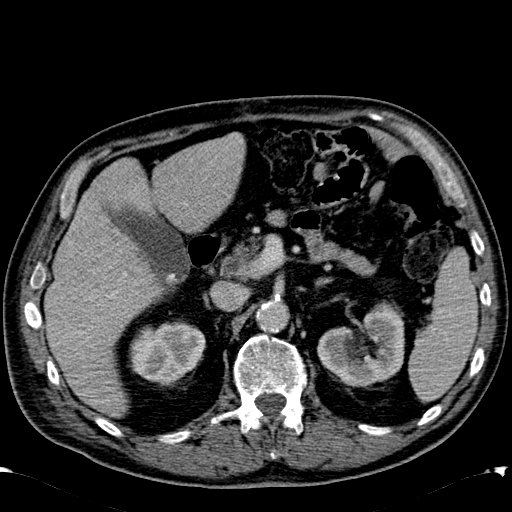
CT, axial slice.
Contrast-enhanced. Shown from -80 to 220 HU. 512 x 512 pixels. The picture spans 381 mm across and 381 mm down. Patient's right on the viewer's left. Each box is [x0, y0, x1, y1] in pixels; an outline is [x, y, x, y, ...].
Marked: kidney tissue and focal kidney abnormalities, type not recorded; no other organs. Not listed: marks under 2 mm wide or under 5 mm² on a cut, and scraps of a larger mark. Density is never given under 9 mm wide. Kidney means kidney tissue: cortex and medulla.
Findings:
Right kidney tissue: [129, 322, 207, 386], at the level of its upper pole. Left kidney [315, 301, 407, 389].
No focal abnormality is marked in the right kidney on this image.